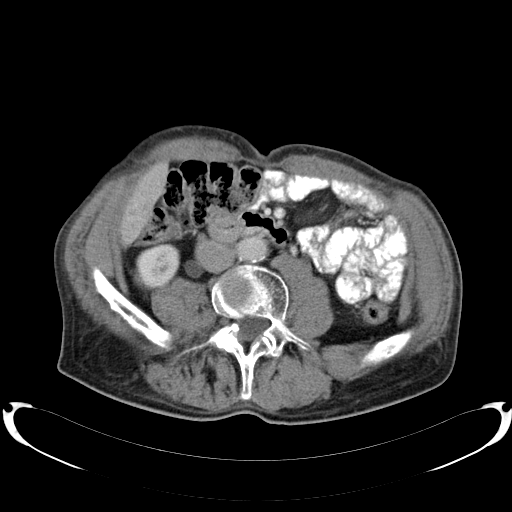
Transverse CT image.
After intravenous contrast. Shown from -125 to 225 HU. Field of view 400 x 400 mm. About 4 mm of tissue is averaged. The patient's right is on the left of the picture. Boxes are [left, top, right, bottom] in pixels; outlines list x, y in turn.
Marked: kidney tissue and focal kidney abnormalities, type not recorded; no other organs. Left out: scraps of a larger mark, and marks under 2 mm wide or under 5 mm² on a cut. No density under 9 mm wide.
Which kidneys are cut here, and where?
Right kidney tissue: [135, 242, 181, 290], cut through its lower pole. The left kidney ends at about this level.
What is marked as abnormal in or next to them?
No focal abnormality is recorded in the right kidney on this cut.